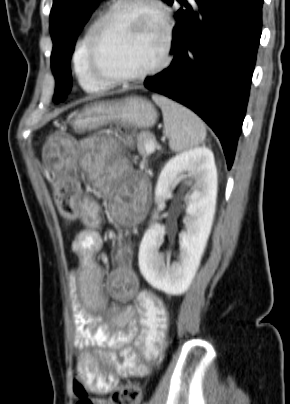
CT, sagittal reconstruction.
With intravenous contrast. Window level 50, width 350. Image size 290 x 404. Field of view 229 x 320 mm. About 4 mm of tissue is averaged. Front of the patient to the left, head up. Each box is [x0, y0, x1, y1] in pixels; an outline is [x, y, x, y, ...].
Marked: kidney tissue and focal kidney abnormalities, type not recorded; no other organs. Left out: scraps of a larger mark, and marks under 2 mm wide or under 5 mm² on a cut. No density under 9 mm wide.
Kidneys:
The left renal parenchyma is at [137, 145, 219, 297].
No focal abnormality is marked in the left kidney on this image.